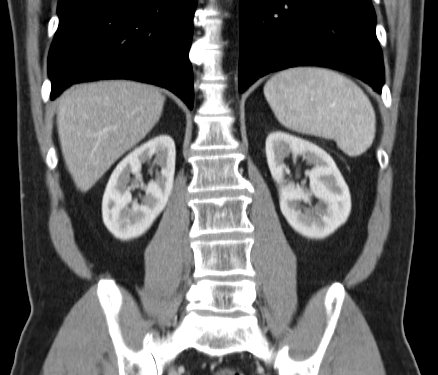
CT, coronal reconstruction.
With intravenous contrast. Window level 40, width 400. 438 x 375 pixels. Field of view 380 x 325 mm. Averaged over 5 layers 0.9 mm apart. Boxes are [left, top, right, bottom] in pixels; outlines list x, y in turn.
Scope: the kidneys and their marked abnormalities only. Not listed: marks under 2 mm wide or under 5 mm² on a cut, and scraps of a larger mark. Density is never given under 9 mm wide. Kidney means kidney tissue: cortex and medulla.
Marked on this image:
The right renal parenchyma is at [100, 133, 178, 243]. Left kidney tissue: [263, 129, 353, 241].
No focal lesion is recorded in either kidney on this cut.